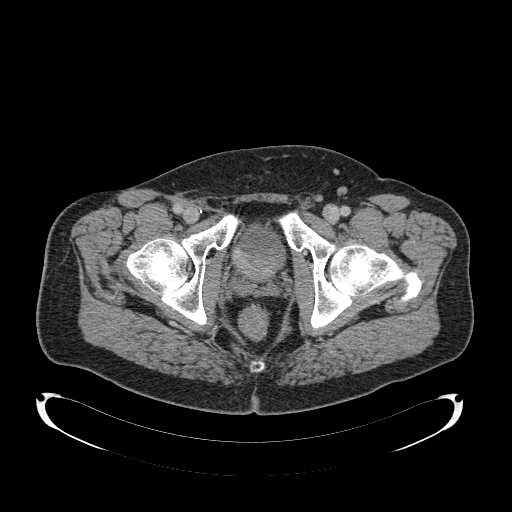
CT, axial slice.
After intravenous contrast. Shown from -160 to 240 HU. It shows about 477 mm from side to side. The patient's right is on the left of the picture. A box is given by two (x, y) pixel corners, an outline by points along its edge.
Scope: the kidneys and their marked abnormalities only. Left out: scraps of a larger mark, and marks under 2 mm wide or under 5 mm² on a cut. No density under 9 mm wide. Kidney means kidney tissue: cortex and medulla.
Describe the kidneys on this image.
This slice is roughly 21 cm below the level of the kidneys and shows no kidney.